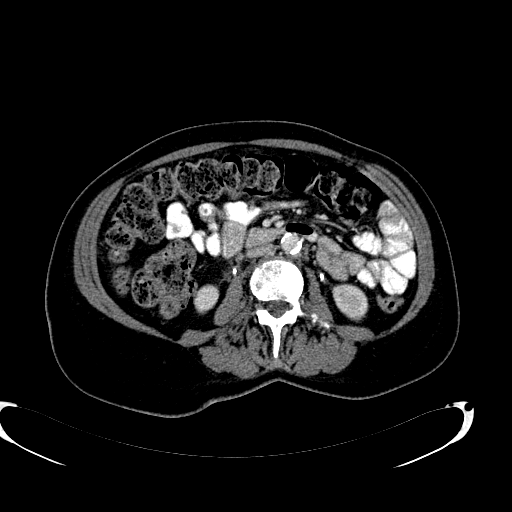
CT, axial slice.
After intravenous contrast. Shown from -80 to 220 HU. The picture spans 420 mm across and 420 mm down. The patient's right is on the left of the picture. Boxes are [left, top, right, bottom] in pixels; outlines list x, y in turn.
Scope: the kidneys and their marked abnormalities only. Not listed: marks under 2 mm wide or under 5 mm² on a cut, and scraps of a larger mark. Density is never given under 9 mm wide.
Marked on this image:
Right kidney [193, 282, 220, 317], at the level of its lower pole. Left kidney [331, 282, 370, 323]; the slice crosses its lower pole.
No focal abnormality is marked in either kidney on this image.